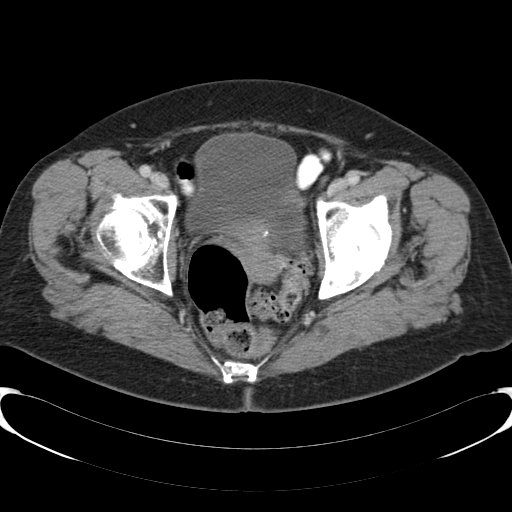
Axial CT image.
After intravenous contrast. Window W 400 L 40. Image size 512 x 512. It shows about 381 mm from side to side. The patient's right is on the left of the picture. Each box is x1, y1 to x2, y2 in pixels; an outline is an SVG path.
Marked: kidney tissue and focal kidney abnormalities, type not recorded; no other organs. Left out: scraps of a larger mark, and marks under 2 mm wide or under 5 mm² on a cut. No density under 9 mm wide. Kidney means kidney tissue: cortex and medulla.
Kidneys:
This slice is roughly 12 cm below the level of the kidneys and shows no kidney.